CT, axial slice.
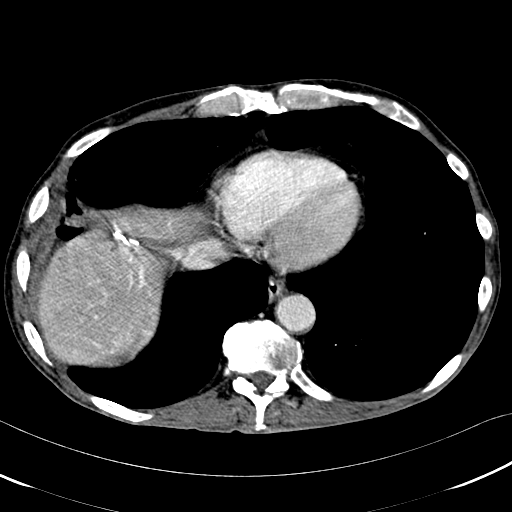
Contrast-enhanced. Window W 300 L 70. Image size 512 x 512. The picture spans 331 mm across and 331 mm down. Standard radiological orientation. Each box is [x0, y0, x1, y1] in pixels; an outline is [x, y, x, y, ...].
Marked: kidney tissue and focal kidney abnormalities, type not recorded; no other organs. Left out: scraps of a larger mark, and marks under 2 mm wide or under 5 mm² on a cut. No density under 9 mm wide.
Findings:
This slice is roughly 3 cm above the level of the kidneys and shows no kidney.